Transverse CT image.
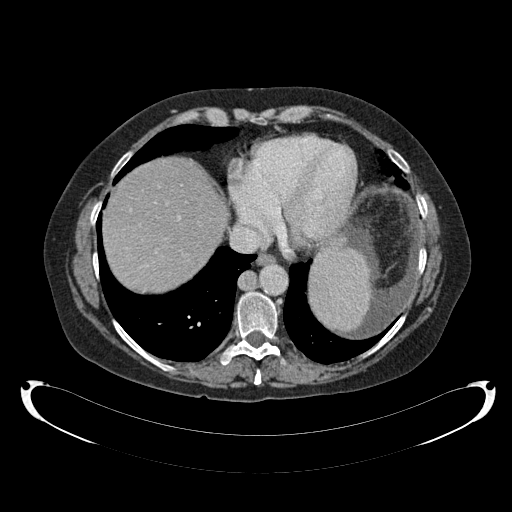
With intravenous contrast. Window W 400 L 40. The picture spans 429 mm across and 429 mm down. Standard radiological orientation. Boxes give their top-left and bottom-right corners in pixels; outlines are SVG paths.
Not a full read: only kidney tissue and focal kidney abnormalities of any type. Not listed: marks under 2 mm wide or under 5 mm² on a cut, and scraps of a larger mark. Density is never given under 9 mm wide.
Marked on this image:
This slice is roughly 6 cm above the level of the kidney and shows no kidney.